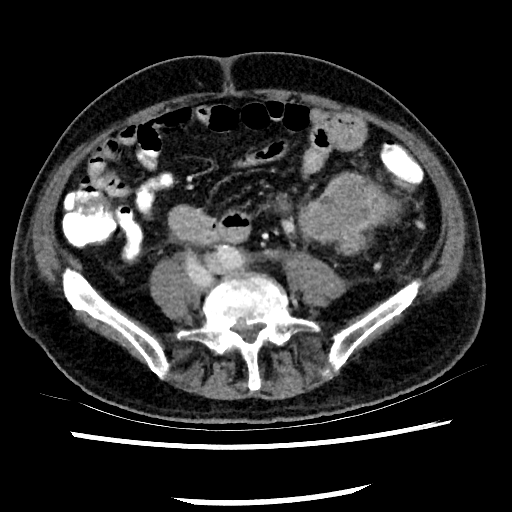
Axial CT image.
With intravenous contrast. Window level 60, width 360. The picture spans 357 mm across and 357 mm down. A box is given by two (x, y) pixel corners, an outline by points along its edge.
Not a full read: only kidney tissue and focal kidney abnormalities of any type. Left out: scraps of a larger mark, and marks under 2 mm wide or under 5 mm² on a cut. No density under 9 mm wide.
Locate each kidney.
No right kidney on this image. No left kidney tissue is outlined on this cut, only the lesion.
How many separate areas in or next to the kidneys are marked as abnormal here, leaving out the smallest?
One.
Lesion of the left kidney, 71 by 56 mm, outline (347, 173) (358, 175) (372, 182) (383, 193) (394, 199) (398, 203) (400, 210) (392, 215) (386, 224) (379, 223) (376, 226) (367, 229) (363, 233) (364, 244) (360, 251) (352, 254) (341, 254) (337, 247) (336, 238) (330, 239) (329, 241) (323, 243) (317, 243) (301, 230) (299, 221) (300, 214) (305, 207) (311, 204) (333, 181); average density 75 HU.